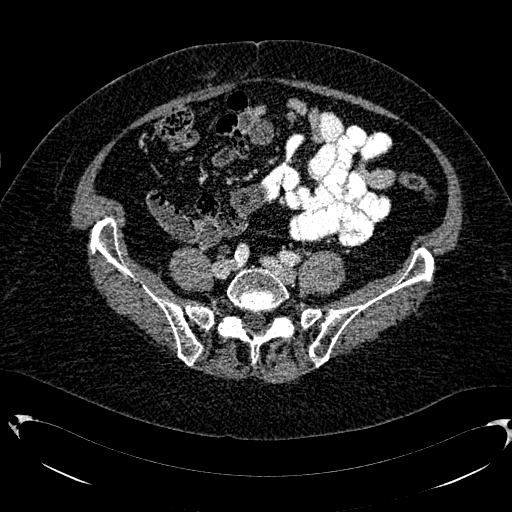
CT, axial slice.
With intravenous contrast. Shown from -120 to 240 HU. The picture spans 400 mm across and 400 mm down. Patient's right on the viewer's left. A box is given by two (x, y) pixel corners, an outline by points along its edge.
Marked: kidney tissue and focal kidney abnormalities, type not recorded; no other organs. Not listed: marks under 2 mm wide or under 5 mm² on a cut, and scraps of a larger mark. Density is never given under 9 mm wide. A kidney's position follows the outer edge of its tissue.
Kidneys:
The slice lies below the level of the kidneys, by roughly 3 cm; no kidney tissue is cut.